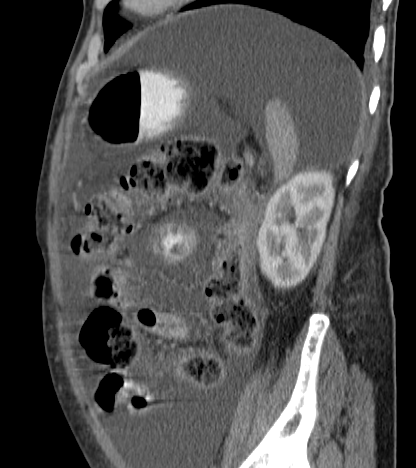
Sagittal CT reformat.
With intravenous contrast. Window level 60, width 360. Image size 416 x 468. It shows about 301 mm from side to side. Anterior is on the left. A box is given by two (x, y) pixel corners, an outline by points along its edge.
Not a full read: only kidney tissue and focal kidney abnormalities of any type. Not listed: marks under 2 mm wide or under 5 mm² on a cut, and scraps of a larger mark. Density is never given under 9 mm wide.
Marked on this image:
Left kidney (257, 169)-(336, 290).
The left kidney shows no marked abnormality here.